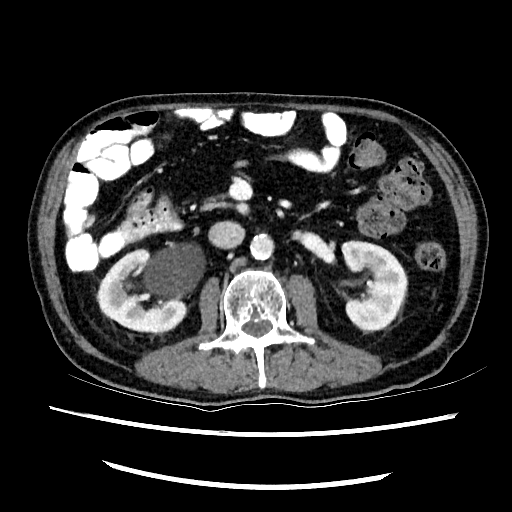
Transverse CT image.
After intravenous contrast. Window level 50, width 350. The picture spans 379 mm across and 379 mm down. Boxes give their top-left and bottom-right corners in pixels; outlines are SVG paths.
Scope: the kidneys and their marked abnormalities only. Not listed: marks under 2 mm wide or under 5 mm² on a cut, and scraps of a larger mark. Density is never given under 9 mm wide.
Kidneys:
Right kidney tissue: outline M136 250L147 251L149 253V261L146 263V265L139 268L138 266L137 267L128 275L126 280L124 281V289L126 290L128 296H138L139 306L141 308L146 309L147 311H148L149 309L161 308L169 301H181L186 308L185 316L182 318L181 322L172 330L158 332L157 334H154L153 332L132 331L130 328L124 327L115 320H112L110 317H108L101 311L99 300L97 296L99 293L101 282L116 262L125 257L127 254L133 253Z, at the level of its interpolar region. Left kidney tissue: outline M350 240L372 243L382 247L383 249L388 250L403 266L405 274L407 276V289L405 290L404 300L401 304L399 312L394 317L392 322L382 330H362L361 328L355 326L351 322L350 318L347 316V301H364L368 299L369 296L367 295V288L369 287L367 286V281H372L374 279V275L372 271L367 269L365 266L357 272H353L350 270L349 266L344 261L342 245L344 242Z; the slice crosses its interpolar region.
No focal abnormality is marked in either kidney on this image.